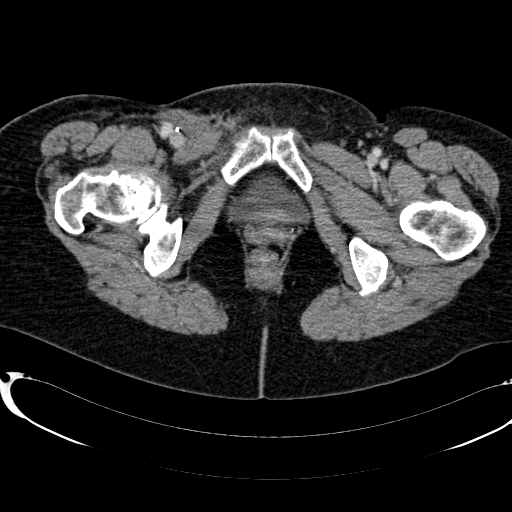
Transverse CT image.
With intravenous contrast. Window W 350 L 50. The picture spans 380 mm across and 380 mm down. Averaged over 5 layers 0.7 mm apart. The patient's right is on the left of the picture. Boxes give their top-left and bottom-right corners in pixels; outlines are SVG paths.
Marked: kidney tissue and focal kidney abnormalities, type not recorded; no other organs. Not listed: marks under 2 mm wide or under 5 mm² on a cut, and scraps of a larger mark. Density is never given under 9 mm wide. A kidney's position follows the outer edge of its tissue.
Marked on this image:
This slice is roughly 16 cm below the level of the kidneys and shows no kidney.